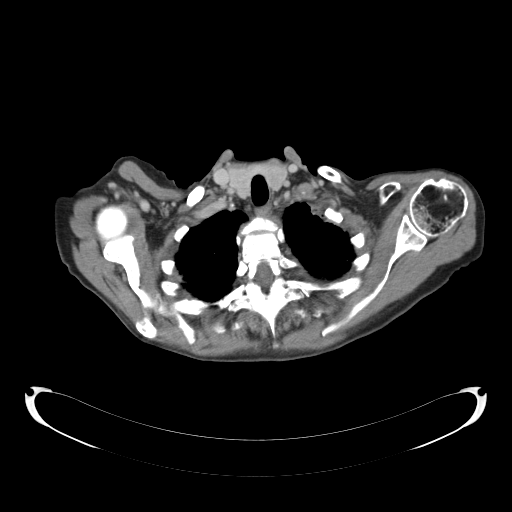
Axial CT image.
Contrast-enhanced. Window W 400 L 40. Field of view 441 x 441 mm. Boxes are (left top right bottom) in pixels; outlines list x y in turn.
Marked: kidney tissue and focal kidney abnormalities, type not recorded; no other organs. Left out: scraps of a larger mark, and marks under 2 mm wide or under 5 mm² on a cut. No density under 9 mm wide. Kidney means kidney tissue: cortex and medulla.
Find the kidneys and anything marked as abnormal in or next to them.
This slice is about 21 cm above the level of the kidneys and shows no kidney.